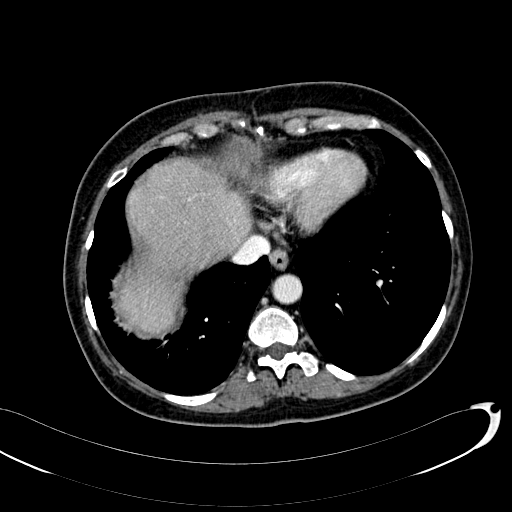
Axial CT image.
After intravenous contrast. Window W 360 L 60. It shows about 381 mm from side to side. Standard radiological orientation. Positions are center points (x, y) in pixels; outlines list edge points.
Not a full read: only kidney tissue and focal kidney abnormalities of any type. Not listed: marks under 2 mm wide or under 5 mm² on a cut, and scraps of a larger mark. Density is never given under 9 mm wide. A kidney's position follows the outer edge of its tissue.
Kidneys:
No kidney is on this slice, which lies roughly 7 cm above the level of the kidneys.